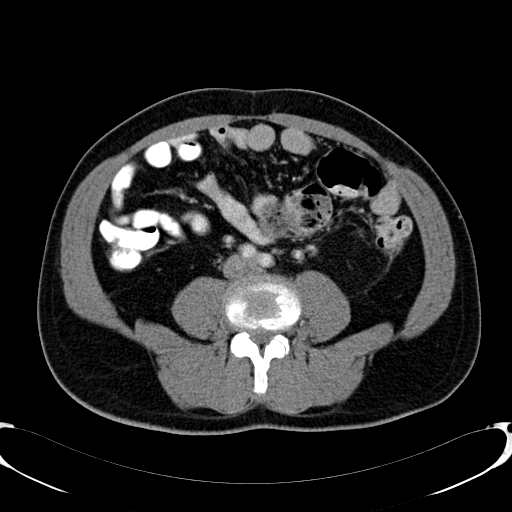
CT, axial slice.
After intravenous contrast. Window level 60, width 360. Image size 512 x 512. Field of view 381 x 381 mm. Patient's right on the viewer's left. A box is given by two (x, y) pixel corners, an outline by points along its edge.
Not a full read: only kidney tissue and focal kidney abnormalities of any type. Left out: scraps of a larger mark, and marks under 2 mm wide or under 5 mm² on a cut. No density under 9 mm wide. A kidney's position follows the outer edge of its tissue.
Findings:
The slice lies below the level of the kidneys, by about 3 cm; no kidney tissue is cut.